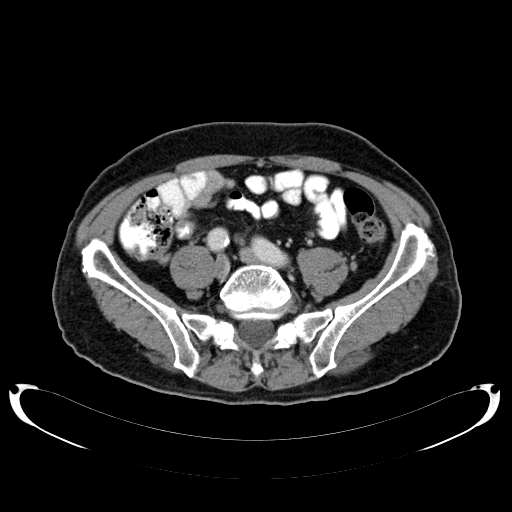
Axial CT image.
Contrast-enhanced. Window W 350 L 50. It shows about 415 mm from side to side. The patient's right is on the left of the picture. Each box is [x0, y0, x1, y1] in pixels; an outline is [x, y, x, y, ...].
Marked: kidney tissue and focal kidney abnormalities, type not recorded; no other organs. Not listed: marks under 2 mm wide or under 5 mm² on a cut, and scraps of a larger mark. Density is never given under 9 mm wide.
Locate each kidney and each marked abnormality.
The slice lies below the level of the kidneys, by about 6 cm; no kidney tissue is cut.